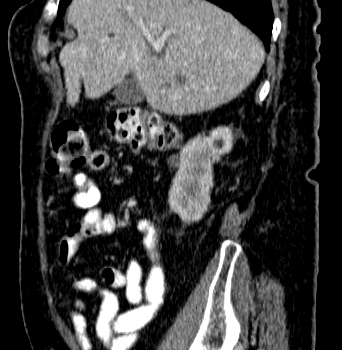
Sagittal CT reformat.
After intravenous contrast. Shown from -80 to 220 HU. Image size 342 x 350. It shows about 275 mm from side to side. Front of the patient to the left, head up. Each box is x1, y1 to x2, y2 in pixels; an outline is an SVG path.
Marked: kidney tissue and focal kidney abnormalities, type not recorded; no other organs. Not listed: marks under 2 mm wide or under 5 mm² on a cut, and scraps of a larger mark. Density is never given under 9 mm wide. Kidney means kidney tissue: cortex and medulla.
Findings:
Right kidney tissue: outline M217 127H228L229 131L231 132L232 144L224 157L216 159L213 165V184L209 191L208 208L203 215V218L198 222H192L190 224H186L177 214L174 213L169 205V192L173 184L175 173L181 162L179 160L180 155L183 147L190 140L196 138L201 134H207Z.
15 x 12 mm focal abnormality of the right kidney, anterior part, at x1=166 y1=152 x2=182 y2=171; mean about 30 HU, darker than the nearby kidney tissue (about 110 HU). Focal abnormality of the right kidney, posterior part, 11 x 10 mm, at x1=212 y1=137 x2=226 y2=150; average density 10 HU, darker than the nearby kidney tissue (about 120 HU). Focal abnormality of the right kidney, posterior part, 17 x 11 mm, at x1=227 y1=126 x2=248 y2=141; average density 0 HU, hypodense to the adjacent parenchyma (130 HU).